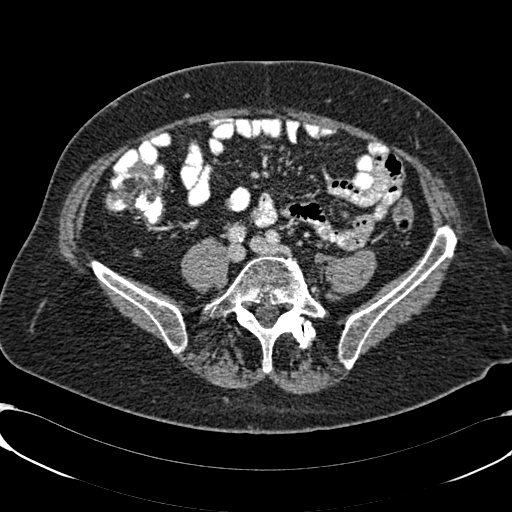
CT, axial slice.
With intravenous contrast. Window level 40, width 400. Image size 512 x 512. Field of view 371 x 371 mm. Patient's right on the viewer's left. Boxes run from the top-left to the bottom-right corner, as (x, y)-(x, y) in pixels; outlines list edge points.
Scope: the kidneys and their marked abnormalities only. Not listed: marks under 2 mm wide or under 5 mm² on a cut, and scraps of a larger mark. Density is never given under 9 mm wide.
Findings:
No kidney is on this slice, which lies roughly 3 cm below the level of the kidneys.